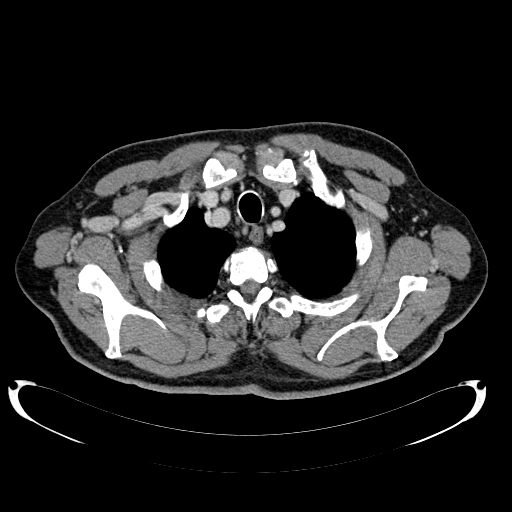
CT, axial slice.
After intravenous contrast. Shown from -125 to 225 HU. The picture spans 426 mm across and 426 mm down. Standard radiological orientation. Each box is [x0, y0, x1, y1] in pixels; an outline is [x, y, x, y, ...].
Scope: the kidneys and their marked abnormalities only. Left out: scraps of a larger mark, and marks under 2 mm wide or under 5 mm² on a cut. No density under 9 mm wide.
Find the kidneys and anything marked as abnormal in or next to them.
No kidney is on this slice, which lies about 25 cm above the level of the kidneys.